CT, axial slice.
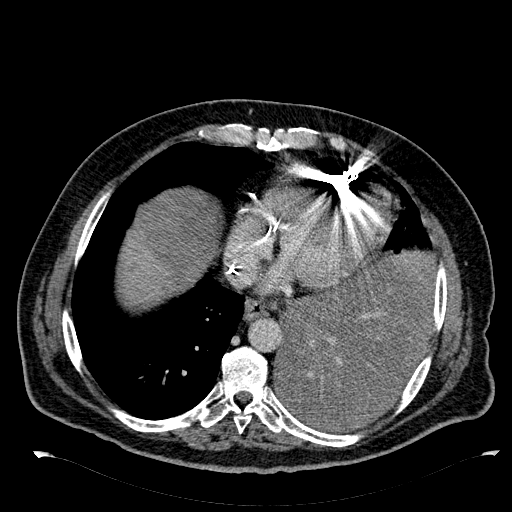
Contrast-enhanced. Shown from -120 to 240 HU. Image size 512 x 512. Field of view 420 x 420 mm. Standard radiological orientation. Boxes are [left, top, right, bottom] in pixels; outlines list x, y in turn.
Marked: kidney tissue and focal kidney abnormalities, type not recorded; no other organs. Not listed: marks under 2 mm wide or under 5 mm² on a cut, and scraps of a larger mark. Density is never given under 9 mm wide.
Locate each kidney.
The slice lies above the level of the kidneys, by roughly 10 cm; no kidney tissue is cut.
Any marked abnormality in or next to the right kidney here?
No.
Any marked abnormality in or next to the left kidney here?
No.